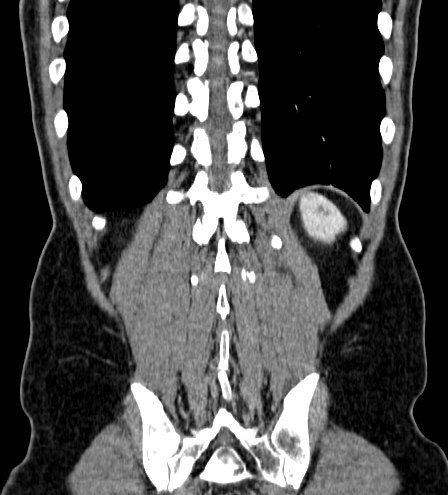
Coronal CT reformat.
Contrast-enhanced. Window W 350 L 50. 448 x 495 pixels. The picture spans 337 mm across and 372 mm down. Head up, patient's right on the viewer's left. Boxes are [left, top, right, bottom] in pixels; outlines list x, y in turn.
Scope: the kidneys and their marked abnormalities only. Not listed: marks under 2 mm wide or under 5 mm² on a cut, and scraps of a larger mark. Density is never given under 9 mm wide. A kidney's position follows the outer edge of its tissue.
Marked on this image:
No right kidney on this image. Left kidney tissue: outline [307, 193, 317, 193, 329, 199, 343, 215, 345, 227, 343, 231, 341, 231, 337, 235, 337, 237, 329, 241, 325, 241, 323, 239, 312, 237, 306, 231, 303, 225, 303, 212, 301, 199, 299, 196].
The left kidney shows no marked focal lesion here.